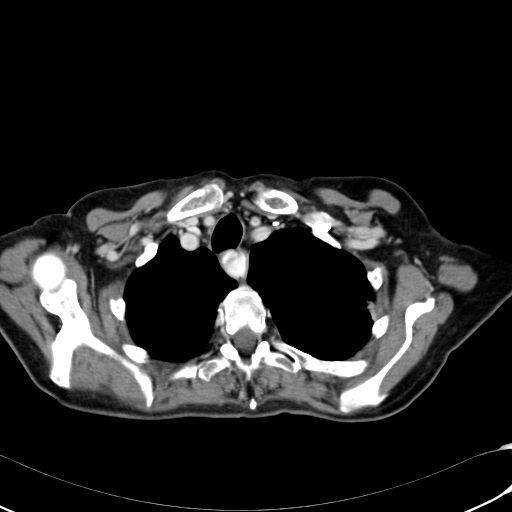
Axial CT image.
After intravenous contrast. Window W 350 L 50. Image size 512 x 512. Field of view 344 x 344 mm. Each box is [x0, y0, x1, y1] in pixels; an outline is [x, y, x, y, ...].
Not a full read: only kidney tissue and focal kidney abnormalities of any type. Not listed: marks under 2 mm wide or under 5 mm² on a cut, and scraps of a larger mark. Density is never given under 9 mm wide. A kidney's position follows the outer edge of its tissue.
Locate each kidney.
This slice is roughly 21 cm above the level of the kidneys and shows no kidney.
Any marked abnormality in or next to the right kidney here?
No.
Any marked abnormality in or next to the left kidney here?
No.